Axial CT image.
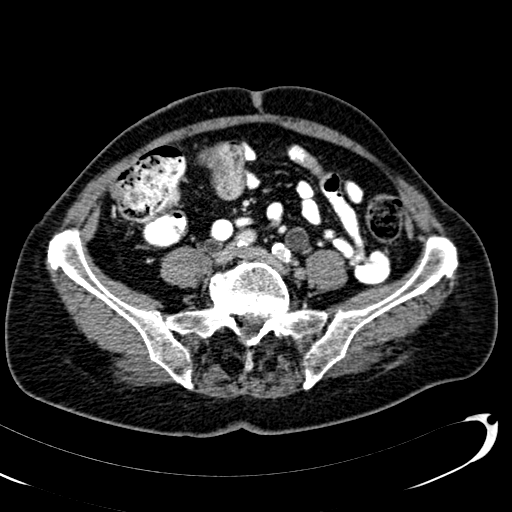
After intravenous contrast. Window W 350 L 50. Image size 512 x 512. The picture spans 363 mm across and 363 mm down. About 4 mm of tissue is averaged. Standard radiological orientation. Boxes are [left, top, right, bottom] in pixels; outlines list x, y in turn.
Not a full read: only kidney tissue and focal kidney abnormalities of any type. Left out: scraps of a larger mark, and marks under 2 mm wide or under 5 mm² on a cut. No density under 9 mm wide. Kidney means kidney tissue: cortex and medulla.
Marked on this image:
The slice lies below the level of the kidneys, by roughly 3 cm; no kidney tissue is cut.